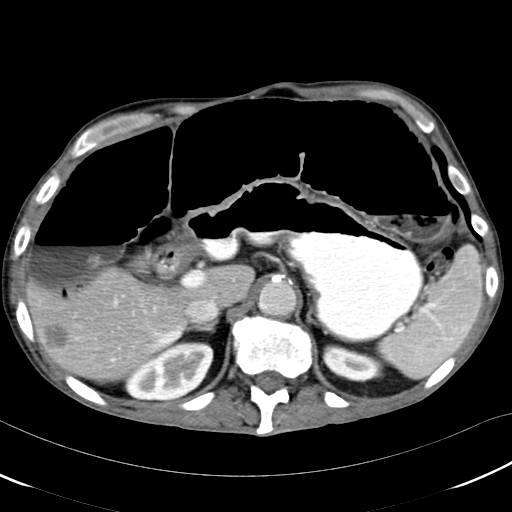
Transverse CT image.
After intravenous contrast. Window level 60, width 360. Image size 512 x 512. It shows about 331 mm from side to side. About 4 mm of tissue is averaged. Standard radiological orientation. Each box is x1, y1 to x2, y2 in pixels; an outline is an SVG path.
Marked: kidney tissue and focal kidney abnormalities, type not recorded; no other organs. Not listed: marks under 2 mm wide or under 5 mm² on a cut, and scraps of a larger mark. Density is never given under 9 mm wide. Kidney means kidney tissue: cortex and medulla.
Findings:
Right kidney tissue: outline M178 345H207L212 349L213 360L211 362L210 368L206 372L204 378L198 386L189 393L179 397L178 399L170 400L139 399L129 393L128 383L130 381V377L136 369L149 360L153 359L161 352L171 349Z; the slice crosses its upper pole. Left kidney tissue: outline M326 348H340L347 352L358 354L370 360L378 367V370L370 378L366 380L349 379L339 374H335L329 369L324 361V351Z; the slice crosses its upper pole.
No focal lesion is recorded in either kidney on this cut.